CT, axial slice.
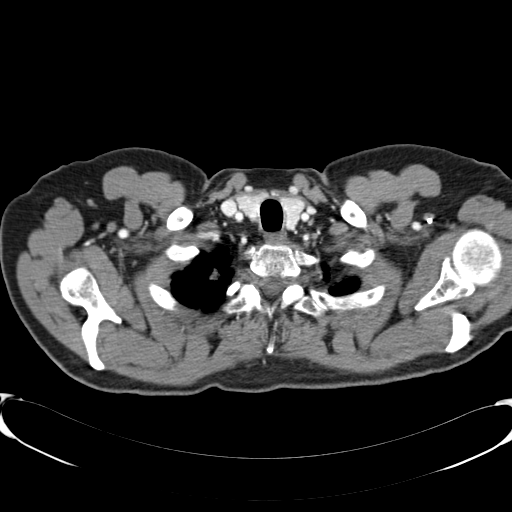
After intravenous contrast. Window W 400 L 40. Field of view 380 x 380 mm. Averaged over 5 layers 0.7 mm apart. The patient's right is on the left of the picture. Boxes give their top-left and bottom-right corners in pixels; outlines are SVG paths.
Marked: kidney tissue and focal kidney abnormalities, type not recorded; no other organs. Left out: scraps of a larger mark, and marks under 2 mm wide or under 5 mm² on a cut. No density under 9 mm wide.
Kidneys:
This slice is about 30 cm above the level of the kidneys and shows no kidney.